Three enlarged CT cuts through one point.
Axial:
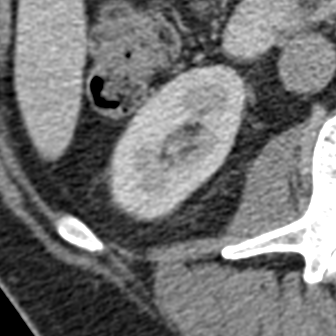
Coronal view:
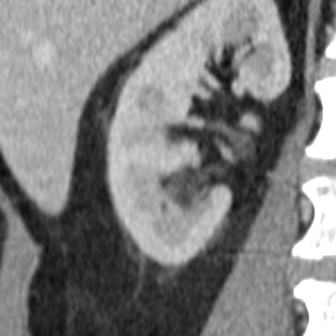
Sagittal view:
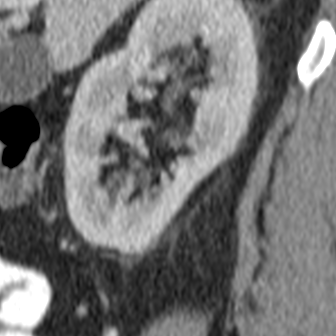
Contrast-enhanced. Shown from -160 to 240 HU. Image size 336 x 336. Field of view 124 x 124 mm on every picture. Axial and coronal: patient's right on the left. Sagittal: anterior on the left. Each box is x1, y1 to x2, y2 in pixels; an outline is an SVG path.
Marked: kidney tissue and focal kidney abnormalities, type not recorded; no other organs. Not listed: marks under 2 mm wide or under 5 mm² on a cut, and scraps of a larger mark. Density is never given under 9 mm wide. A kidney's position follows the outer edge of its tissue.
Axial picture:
Right kidney tissue: x1=108 y1=63 x2=248 y2=223, cut through its lower third.
No focal abnormality is marked in the right kidney on this image.
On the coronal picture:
The right renal parenchyma is at x1=104 y1=0 x2=295 y2=271.
The right kidney shows no marked lesion here.
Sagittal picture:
The right renal parenchyma is at x1=61 y1=0 x2=262 y2=255.
The right kidney shows no marked lesion here.